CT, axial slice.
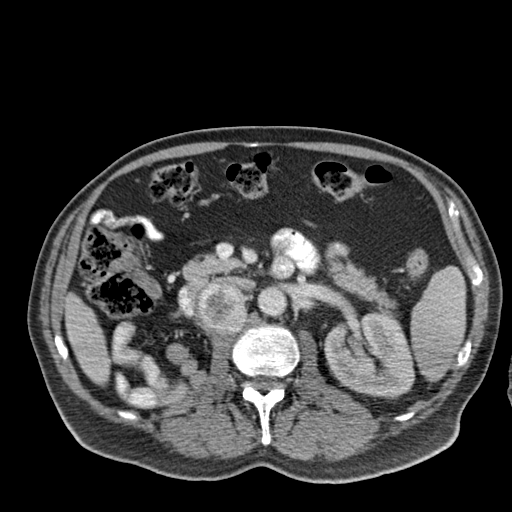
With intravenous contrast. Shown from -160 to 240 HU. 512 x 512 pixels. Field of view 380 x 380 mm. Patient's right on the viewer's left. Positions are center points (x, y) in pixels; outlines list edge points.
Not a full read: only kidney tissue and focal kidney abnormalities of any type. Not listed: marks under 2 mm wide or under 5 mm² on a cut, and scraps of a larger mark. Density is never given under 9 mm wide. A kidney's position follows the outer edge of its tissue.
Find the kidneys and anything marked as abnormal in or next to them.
Right kidney tissue: outline (214, 283) (226, 283) (237, 289) (245, 298) (247, 304) (245, 325) (241, 330) (236, 333) (211, 333) (207, 331) (201, 324) (199, 318) (200, 295) (207, 286), as outlined; it is close to the midline and possibly not kidney. Left kidney tissue: outline (372, 313) (389, 315) (397, 320) (401, 325) (409, 347) (411, 358) (414, 364) (415, 381) (412, 387) (406, 393) (400, 396) (376, 396) (354, 391) (342, 384) (331, 371) (330, 365) (327, 361) (325, 351) (327, 336) (337, 326) (346, 325) (347, 329) (343, 334) (342, 343) (344, 349) (358, 358) (362, 358) (372, 362) (378, 371) (381, 371) (383, 369) (384, 364) (376, 354) (371, 352) (372, 350) (365, 339) (365, 336) (359, 327) (361, 319) (365, 315).
No lesion is recorded in either kidney on this cut.